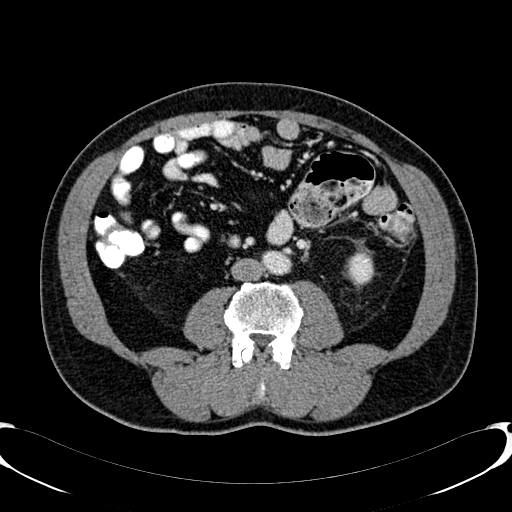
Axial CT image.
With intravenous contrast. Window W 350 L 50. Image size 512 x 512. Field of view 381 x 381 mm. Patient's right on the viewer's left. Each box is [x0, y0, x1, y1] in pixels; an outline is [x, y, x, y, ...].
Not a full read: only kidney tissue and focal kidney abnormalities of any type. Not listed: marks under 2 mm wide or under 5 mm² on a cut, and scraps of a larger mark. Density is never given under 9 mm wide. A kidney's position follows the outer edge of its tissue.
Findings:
The right kidney is not seen on this cut. Left kidney tissue: [346, 253, 376, 287]; the slice crosses its lower pole.
The left kidney shows no marked lesion here.